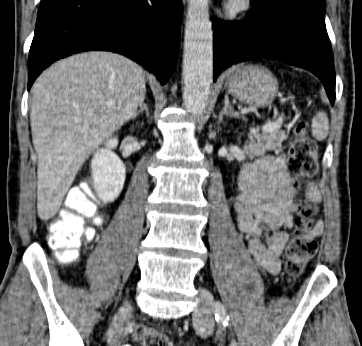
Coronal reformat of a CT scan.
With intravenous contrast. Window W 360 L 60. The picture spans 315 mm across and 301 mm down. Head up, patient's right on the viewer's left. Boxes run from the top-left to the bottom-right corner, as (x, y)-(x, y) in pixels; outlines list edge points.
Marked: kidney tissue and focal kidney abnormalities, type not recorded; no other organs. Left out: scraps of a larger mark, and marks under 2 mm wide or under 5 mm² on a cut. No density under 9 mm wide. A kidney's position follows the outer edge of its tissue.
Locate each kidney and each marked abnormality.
Right kidney tissue: outline (114, 140) (117, 143) (112, 150) (126, 167) (126, 177) (123, 189) (116, 199) (116, 201) (103, 202) (93, 192) (93, 177) (91, 175) (91, 169) (93, 161) (95, 159) (96, 150) (98, 150) (101, 146) (105, 146) (106, 143) (109, 143). The left kidney is not seen on this cut.
The right kidney shows no marked abnormality here.